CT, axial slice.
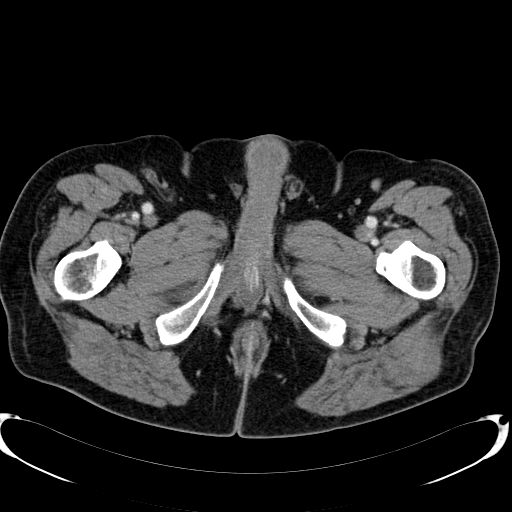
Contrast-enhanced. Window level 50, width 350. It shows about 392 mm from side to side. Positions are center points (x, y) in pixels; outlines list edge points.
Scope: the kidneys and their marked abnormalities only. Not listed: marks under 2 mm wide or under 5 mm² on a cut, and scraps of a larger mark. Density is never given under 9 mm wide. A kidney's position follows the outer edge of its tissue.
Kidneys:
The slice lies below the level of the kidneys, by about 21 cm; no kidney tissue is cut.